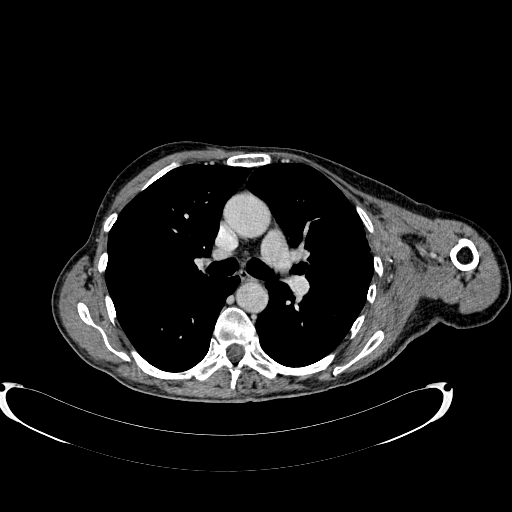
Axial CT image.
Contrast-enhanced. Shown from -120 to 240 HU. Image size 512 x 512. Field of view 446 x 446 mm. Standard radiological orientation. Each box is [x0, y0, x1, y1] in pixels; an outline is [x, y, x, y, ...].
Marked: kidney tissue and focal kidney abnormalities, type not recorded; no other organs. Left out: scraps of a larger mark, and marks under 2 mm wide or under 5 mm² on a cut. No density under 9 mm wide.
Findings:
No kidney is on this slice, which lies about 18 cm above the level of the kidneys.